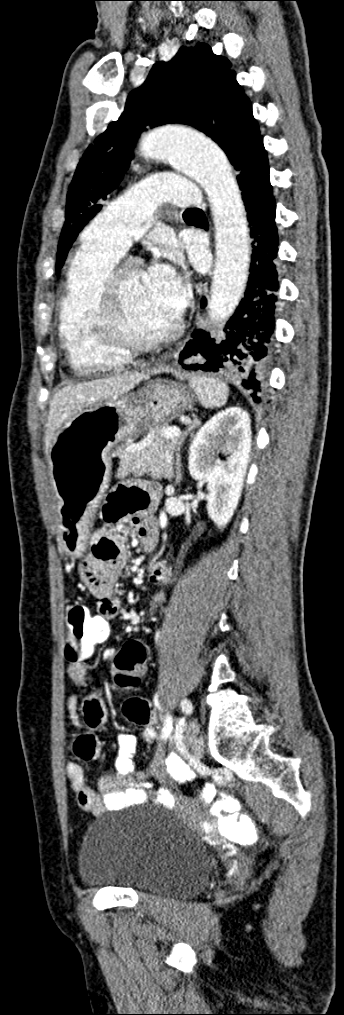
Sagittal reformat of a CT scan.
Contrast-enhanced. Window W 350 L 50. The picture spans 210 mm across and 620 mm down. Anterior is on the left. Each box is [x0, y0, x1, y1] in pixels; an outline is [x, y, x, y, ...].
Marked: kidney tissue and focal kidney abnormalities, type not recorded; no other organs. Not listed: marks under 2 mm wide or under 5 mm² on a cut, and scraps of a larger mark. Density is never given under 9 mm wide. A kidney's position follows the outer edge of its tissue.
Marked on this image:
Left kidney tissue: outline [226, 408, 240, 408, 250, 424, 250, 445, 248, 447, 249, 461, 246, 465, 240, 496, 232, 517, 227, 522, 218, 524, 210, 518, 207, 511, 207, 490, 205, 487, 206, 483, 195, 480, 189, 472, 188, 456, 192, 440, 196, 436, 199, 429, 210, 417, 222, 409].
| Finding and side | Description | Size on this cut | Attenuation | Position |
|---|---|---|---|---|
| focal abnormality, left kidney | only its edge is cut here | - | - | [198, 444, 209, 451] |